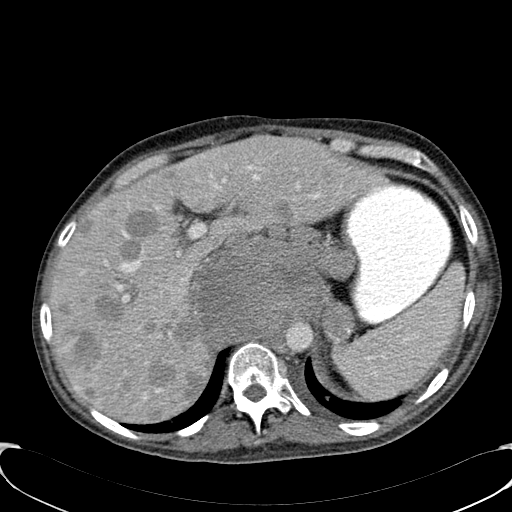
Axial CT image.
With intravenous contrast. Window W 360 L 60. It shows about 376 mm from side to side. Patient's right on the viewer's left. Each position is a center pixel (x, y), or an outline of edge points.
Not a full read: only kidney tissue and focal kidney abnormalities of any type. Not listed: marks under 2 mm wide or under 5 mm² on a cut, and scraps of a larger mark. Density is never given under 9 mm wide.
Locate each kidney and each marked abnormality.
No kidney is on this slice, which lies roughly 3 cm above the level of the kidneys.